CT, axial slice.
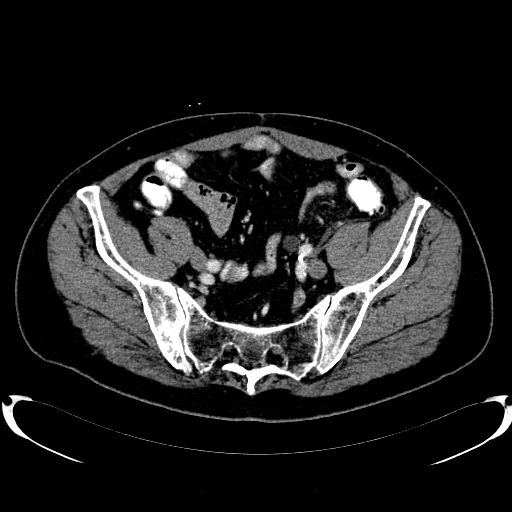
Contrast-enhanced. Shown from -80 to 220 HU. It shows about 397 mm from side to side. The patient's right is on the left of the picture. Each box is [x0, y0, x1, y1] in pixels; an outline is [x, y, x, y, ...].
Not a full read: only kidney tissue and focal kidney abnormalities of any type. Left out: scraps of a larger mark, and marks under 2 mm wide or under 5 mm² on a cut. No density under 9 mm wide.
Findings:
The slice lies below the level of the kidneys, by about 9 cm; no kidney tissue is cut.